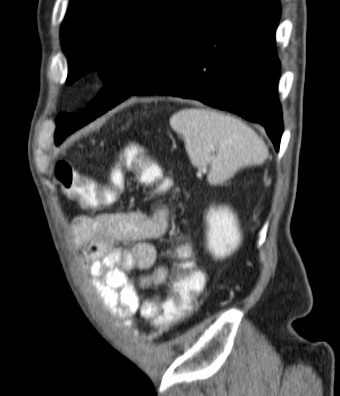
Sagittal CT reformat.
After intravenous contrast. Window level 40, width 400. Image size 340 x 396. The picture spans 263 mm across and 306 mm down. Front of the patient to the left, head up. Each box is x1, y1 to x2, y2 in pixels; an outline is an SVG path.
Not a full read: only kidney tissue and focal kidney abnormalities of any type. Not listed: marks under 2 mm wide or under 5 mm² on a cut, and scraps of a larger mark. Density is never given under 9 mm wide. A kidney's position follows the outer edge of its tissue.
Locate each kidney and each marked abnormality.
Left kidney x1=204 y1=206 x2=243 y2=260.
The left kidney shows no marked focal lesion here.